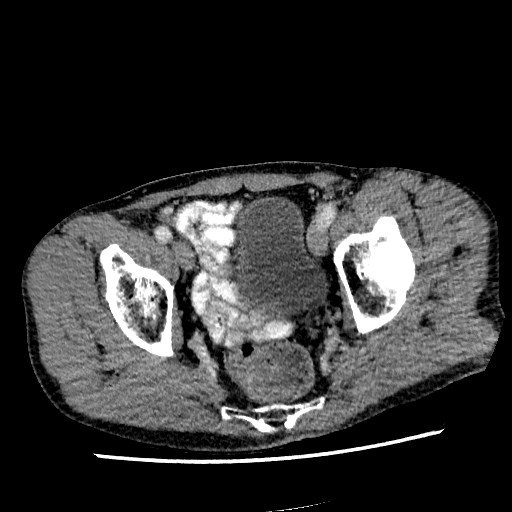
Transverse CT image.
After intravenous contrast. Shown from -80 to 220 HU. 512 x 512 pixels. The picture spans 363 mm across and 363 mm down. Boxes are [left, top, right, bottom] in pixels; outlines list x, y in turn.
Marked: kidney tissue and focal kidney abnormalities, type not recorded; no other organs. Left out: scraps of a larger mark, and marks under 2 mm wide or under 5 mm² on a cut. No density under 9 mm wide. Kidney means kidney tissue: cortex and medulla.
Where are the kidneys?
This slice is about 12 cm below the level of the kidneys and shows no kidney.
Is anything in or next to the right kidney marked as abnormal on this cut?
No.
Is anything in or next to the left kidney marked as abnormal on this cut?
No.